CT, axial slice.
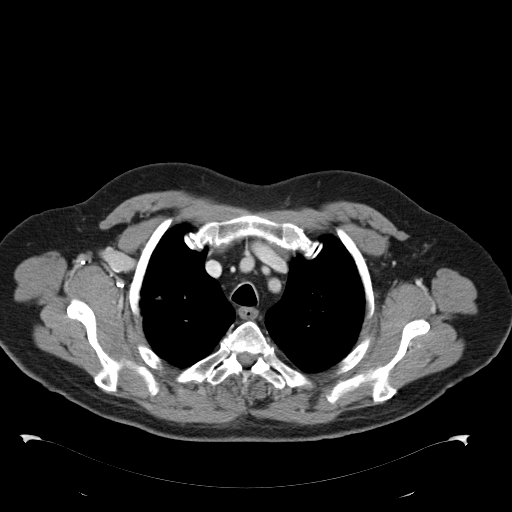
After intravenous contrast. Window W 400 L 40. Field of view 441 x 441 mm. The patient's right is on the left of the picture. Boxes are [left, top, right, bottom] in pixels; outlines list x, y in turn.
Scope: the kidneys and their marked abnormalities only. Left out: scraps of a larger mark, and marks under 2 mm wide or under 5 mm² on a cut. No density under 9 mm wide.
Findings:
This slice is roughly 20 cm above the level of the kidneys and shows no kidney.